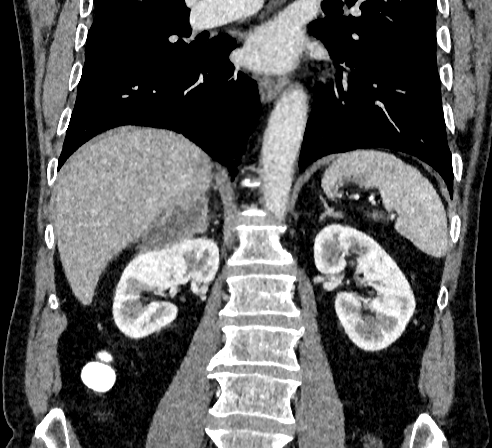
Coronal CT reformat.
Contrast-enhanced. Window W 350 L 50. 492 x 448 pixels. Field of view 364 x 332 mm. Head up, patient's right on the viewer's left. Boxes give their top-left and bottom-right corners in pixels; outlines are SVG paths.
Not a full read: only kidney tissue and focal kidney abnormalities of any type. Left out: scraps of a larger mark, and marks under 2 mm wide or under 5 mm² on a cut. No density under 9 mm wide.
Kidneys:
Right kidney tissue: outline M195 238H203L212 241L219 251V265L212 281L209 284H199L194 282L191 278H190L184 282L176 284L165 290L143 291L140 295V299L145 305H148L154 301L169 302L176 306L177 314L174 320L168 326L147 337L131 338L127 336L119 328L113 318V299L115 297V292L119 280L128 263L132 259L144 253L167 245L176 244Z. The left renal parenchyma is at x1=312 y1=222 x2=417 y2=353.
| Finding | Site and notes | Size | Density | Location |
|---|---|---|---|---|
| mass next to the right kidney | probably adrenal | 6.2 x 3.0 cm | average density 45 HU, darker than the nearby kidney tissue (about 180 HU) | outline M197 199H203L208 203L206 228L204 232L198 233L192 238L176 244L168 245L144 253L139 252L143 246L144 243L138 240L137 237L141 235L149 224L160 220L165 211L173 203Z |
No abnormality is recorded in the left kidney on this cut.